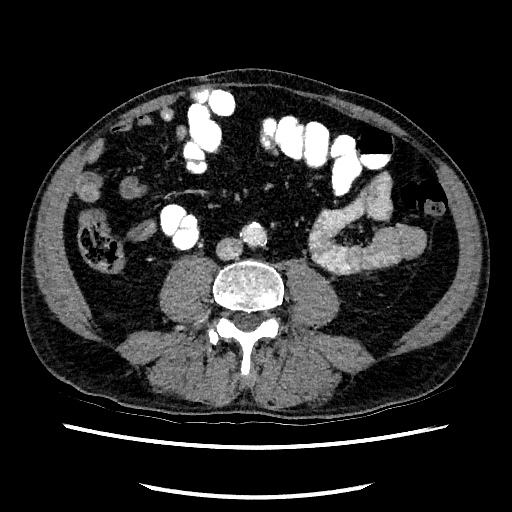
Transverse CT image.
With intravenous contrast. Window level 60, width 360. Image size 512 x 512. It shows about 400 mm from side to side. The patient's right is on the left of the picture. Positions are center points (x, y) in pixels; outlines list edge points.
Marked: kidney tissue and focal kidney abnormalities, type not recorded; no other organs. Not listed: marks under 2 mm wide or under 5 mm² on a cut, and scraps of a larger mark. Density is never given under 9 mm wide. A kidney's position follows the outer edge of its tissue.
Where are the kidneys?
This slice is less than 3 cm below the level of the kidneys and shows no kidney.
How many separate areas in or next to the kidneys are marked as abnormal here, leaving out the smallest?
None.